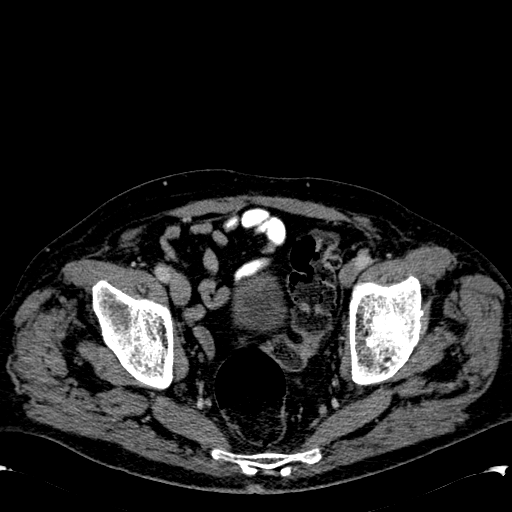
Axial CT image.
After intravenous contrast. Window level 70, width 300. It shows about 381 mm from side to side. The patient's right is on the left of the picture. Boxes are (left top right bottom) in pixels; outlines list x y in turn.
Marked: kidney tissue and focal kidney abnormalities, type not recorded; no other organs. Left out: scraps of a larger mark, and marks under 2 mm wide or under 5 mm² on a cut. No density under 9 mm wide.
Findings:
The slice lies below the level of the kidneys, by about 15 cm; no kidney tissue is cut.